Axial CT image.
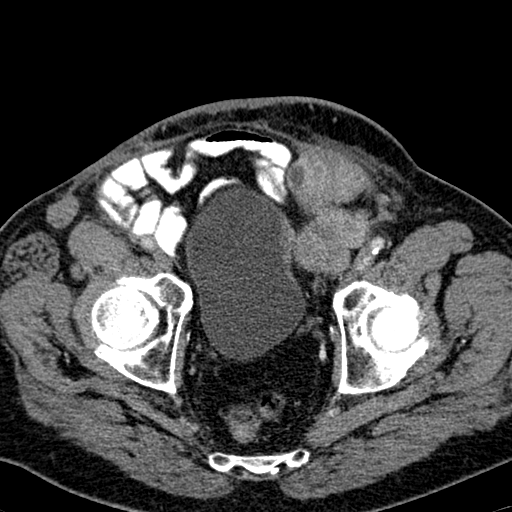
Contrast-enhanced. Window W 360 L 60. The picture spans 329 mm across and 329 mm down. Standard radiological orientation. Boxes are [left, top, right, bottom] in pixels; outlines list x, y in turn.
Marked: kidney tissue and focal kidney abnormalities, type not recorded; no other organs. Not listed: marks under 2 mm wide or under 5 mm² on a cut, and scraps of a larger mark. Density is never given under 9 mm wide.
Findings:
No kidney is on this slice, which lies roughly 14 cm below the level of the kidneys.